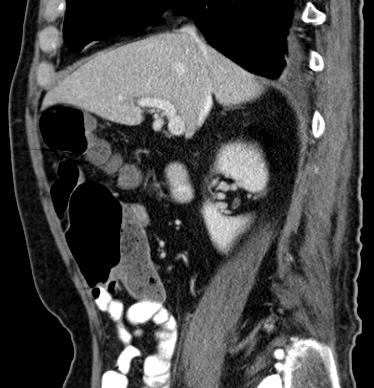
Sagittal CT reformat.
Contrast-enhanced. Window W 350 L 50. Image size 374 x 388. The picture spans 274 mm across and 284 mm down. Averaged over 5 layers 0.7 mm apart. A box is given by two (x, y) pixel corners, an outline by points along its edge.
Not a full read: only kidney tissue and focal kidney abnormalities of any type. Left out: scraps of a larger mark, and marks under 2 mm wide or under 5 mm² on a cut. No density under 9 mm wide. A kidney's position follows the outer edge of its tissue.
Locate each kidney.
Right kidney tissue: in two parts, outline (206, 201) (211, 201) (214, 203) (227, 217) (250, 217) (249, 225) (245, 226) (225, 249) (220, 249) (216, 245) (209, 233) (209, 229) (202, 211) (204, 203) and outline (234, 141) (252, 142) (256, 147) (259, 148) (263, 156) (263, 161) (268, 168) (267, 176) (269, 179) (267, 185) (260, 192) (250, 192) (243, 188) (234, 179) (229, 178) (213, 170) (215, 167) (217, 157) (222, 149) (226, 144).
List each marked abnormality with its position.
No focal abnormality is recorded in the right kidney on this cut.